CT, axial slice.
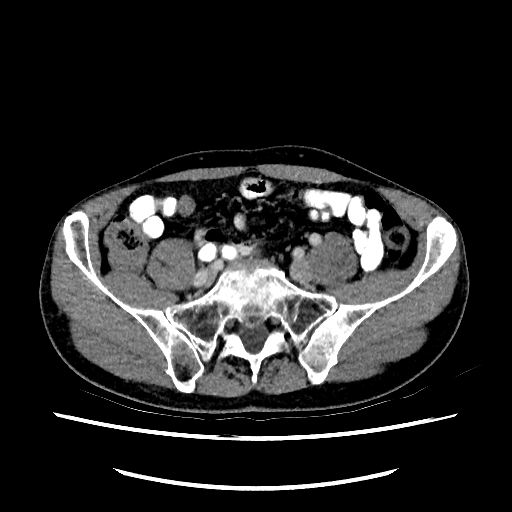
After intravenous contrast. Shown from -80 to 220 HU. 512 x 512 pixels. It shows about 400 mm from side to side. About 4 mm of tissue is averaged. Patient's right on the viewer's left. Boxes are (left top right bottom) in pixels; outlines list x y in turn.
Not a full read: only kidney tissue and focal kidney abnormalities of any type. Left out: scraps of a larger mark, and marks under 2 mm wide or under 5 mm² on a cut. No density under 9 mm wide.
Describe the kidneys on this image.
This slice is roughly 9 cm below the level of the kidneys and shows no kidney.